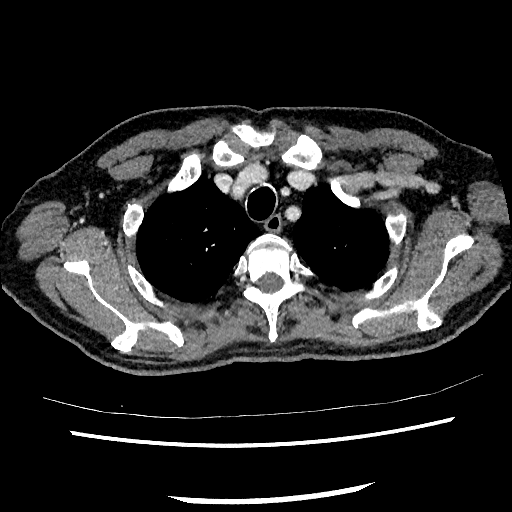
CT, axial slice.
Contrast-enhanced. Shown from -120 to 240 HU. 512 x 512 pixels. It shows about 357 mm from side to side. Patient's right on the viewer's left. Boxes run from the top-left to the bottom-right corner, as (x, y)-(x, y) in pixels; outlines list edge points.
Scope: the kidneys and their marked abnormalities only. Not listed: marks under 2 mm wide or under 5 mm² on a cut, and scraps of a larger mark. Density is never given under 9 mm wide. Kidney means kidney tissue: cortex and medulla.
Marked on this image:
No kidney is on this slice, which lies about 22 cm above the level of the kidneys.